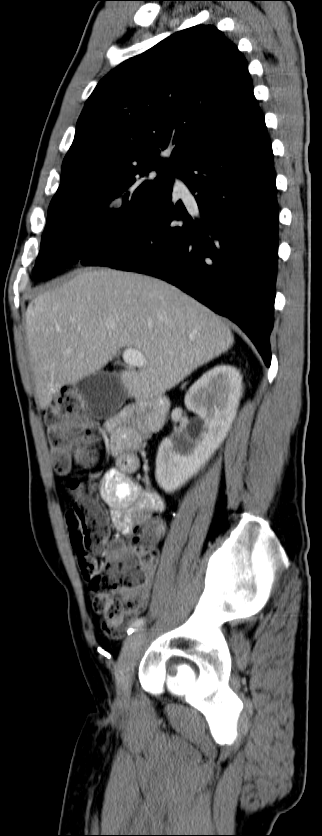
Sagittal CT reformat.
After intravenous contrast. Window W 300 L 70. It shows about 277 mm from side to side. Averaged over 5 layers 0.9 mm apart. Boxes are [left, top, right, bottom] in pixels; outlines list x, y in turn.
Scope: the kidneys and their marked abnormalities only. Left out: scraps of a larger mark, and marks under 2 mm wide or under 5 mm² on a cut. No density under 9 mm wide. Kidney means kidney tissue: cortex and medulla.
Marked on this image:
Right kidney tissue: outline [220, 364, 233, 366, 239, 370, 242, 375, 242, 395, 234, 423, 227, 434, 225, 440, 205, 463, 203, 468, 180, 489, 171, 493, 165, 492, 159, 486, 155, 478, 155, 466, 161, 441, 164, 437, 168, 437, 174, 445, 181, 444, 187, 441, 186, 434, 189, 434, 194, 439, 196, 440, 199, 438, 200, 434, 207, 429, 203, 427, 203, 422, 198, 418, 197, 415, 185, 406, 185, 395, 191, 386, 201, 376, 213, 367].
Focal abnormality of the right kidney, anterior part, 16 x 14 mm, at [167, 429, 188, 446]; about 40 HU inside.